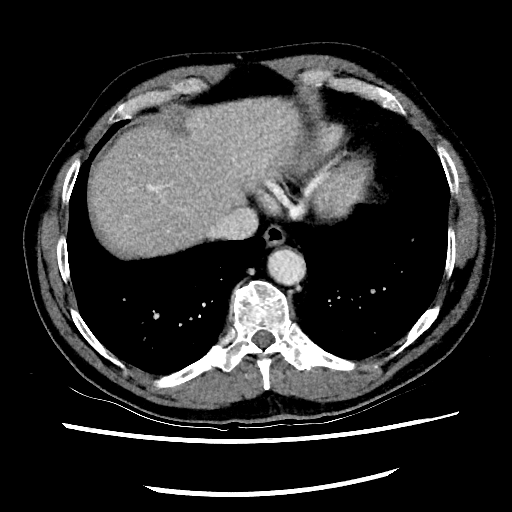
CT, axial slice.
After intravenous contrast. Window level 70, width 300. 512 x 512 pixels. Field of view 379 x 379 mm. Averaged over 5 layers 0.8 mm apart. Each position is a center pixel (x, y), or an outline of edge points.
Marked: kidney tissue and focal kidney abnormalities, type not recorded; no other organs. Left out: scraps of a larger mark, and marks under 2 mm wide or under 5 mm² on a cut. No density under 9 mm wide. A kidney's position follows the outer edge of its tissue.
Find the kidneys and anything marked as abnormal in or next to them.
This slice is about 7 cm above the level of the kidneys and shows no kidney.